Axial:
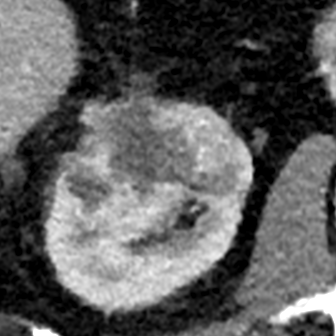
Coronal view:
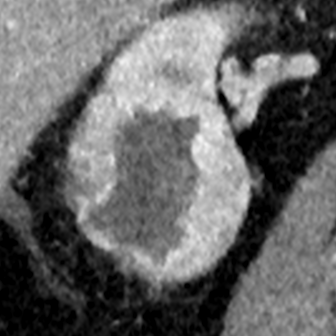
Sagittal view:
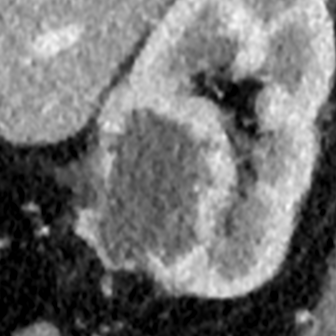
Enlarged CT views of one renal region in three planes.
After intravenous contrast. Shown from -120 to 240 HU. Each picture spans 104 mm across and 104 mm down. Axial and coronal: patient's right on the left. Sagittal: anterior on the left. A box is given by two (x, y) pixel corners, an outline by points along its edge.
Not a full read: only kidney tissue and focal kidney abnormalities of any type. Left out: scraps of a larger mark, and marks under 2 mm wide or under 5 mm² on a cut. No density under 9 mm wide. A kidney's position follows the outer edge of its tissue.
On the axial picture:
Right kidney tissue: outline (142, 100) (174, 100) (186, 105) (192, 105) (214, 115) (230, 131) (232, 139) (236, 142) (241, 142) (249, 153) (252, 163) (252, 182) (248, 186) (242, 201) (242, 210) (237, 217) (237, 224) (235, 232) (232, 235) (232, 240) (225, 247) (225, 252) (219, 260) (200, 275) (193, 278) (189, 283) (159, 300) (131, 306) (102, 306) (75, 296) (62, 280) (58, 268) (52, 261) (48, 247) (48, 218) (52, 200) (66, 161) (85, 138) (87, 132) (86, 115) (90, 106) (104, 103) (112, 104) (112, 108) (104, 117) (104, 129) (112, 143) (110, 155) (112, 174) (122, 181) (130, 180) (134, 192) (138, 195) (142, 196) (158, 183) (170, 183) (178, 180) (199, 192) (206, 194) (219, 193) (233, 185) (237, 176) (235, 170) (228, 166) (212, 172) (203, 172) (194, 167) (194, 162) (191, 160) (194, 152) (182, 135) (172, 128) (163, 129) (159, 127) (152, 118) (149, 109) (141, 105).
Abnormality of the right kidney, 1.4 x 1.2 cm, outline (80, 166) (88, 166) (91, 172) (109, 188) (109, 192) (106, 193) (101, 200) (92, 208) (88, 208) (84, 204) (83, 199) (79, 197) (76, 193) (71, 192) (66, 184) (68, 176) (75, 173); about 20 HU inside, lower than the kidney tissue beside it (about 130 HU). The right kidney has an abnormality of 4.6 x 2.5 cm, anterior part, outline (115, 105) (143, 105) (149, 108) (152, 117) (160, 127) (164, 129) (173, 128) (182, 134) (194, 151) (190, 158) (194, 161) (195, 167) (204, 172) (216, 171) (225, 166) (232, 167) (237, 173) (234, 185) (220, 193) (205, 194) (193, 190) (177, 180) (171, 183) (159, 183) (143, 196) (134, 193) (131, 182) (129, 180) (121, 181) (116, 178) (112, 175) (110, 167) (112, 144) (104, 130) (104, 116); about 30 HU inside, hypodense to the adjacent parenchyma (125 HU).
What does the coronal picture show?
The right renal parenchyma is at (67, 0)-(259, 285).
4.8 x 3.7 cm abnormality of the right kidney, outline (140, 107) (146, 113) (150, 114) (168, 110) (177, 117) (194, 117) (196, 125) (196, 132) (191, 143) (191, 152) (199, 172) (199, 178) (194, 193) (182, 206) (178, 221) (184, 229) (181, 237) (182, 242) (168, 256) (159, 260) (144, 254) (123, 252) (112, 246) (112, 240) (108, 236) (97, 235) (86, 225) (89, 208) (104, 200) (114, 185) (116, 164) (114, 138) (123, 124) (130, 120).
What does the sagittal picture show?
Right kidney tissue: outline (179, 0) (327, 0) (326, 3) (330, 9) (333, 22) (333, 72) (330, 86) (326, 91) (326, 104) (316, 126) (318, 141) (316, 165) (301, 196) (291, 228) (285, 257) (276, 273) (266, 284) (256, 289) (252, 294) (238, 300) (205, 300) (187, 295) (171, 285) (158, 281) (151, 274) (147, 263) (143, 259) (144, 254) (154, 254) (164, 261) (171, 261) (182, 258) (189, 252) (188, 243) (193, 238) (196, 229) (192, 213) (192, 206) (195, 201) (193, 187) (200, 178) (200, 175) (206, 170) (199, 154) (208, 146) (204, 142) (194, 143) (189, 130) (185, 126) (174, 120) (155, 114) (150, 108) (133, 114) (129, 118) (124, 130) (110, 147) (114, 156) (113, 171) (108, 193) (105, 198) (106, 204) (103, 217) (91, 224) (99, 234) (99, 239) (105, 249) (104, 251) (111, 259) (106, 261) (102, 257) (103, 254) (89, 244) (78, 229) (80, 216) (89, 211) (97, 203) (100, 196) (100, 184) (95, 170) (95, 157) (103, 107) (108, 97) (119, 89) (127, 79) (149, 40) (151, 33) (157, 28) (164, 15) (cut off by the picture's edge).
Abnormality of the right kidney, anterior part, 5.1 x 3.2 cm, outline (149, 107) (156, 114) (173, 119) (187, 126) (194, 142) (198, 143) (204, 141) (208, 144) (208, 148) (200, 154) (206, 171) (193, 189) (196, 201) (192, 207) (192, 211) (196, 232) (189, 243) (190, 251) (183, 258) (162, 261) (152, 254) (143, 254) (141, 255) (146, 260) (145, 266) (118, 269) (106, 253) (97, 232) (91, 223) (103, 216) (105, 196) (108, 192) (114, 160) (110, 146) (123, 130) (130, 115).
The abnormality at (102, 103)-(239, 198) (axial), (84, 105)-(201, 262) (coronal) and (89, 105)-(210, 271) (sagittal) is one and the same: right kidney, anterior lower pole, 41 x 36 x 50 mm (transverse x AP x craniocaudal).